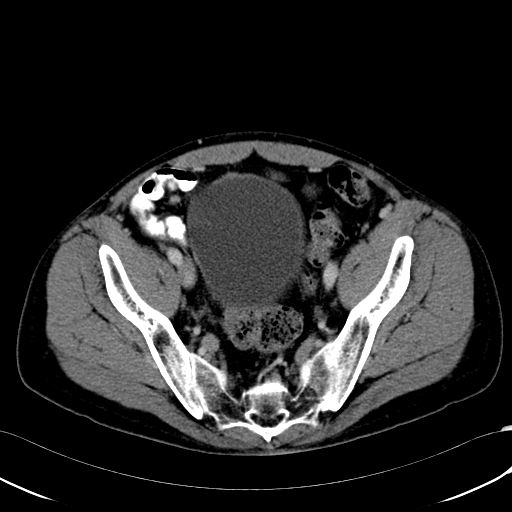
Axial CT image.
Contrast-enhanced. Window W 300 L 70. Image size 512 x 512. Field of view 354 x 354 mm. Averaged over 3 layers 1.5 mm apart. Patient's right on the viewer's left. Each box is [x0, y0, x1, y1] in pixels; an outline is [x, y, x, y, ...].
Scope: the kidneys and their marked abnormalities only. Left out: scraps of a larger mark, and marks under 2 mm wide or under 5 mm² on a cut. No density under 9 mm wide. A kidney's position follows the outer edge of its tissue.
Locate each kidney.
The slice lies below the level of the kidneys, by about 11 cm; no kidney tissue is cut.
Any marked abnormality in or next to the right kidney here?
No.
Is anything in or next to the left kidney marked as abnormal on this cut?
No.